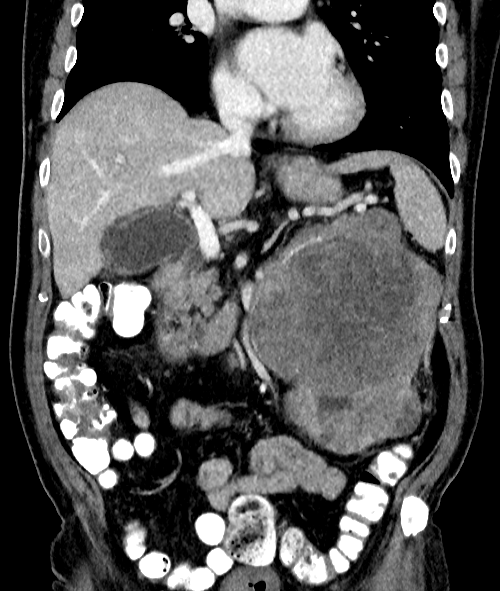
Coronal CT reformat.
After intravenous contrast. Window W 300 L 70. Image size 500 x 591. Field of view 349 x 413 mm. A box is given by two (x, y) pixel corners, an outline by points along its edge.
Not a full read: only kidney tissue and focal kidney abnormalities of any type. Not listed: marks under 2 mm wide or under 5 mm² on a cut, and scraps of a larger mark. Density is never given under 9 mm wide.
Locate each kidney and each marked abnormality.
The right kidney is not seen on this cut. No left kidney tissue is outlined on this cut, only the focal lesion.
Focal lesion of the left kidney, 175 mm, outline (376, 207) (387, 209) (394, 215) (401, 225) (399, 234) (401, 243) (420, 255) (427, 262) (428, 265) (440, 275) (441, 296) (435, 315) (429, 350) (426, 356) (423, 358) (413, 380) (413, 382) (416, 386) (420, 414) (420, 422) (417, 428) (411, 434) (405, 436) (386, 438) (380, 442) (368, 445) (353, 454) (341, 455) (334, 453) (317, 441) (303, 426) (295, 423) (291, 415) (286, 410) (283, 403) (283, 398) (285, 396) (285, 393) (293, 386) (291, 385) (284, 384) (271, 369) (265, 365) (264, 361) (256, 352) (247, 323) (247, 315) (256, 284) (263, 280) (263, 274) (261, 271) (258, 270) (265, 262) (278, 258) (279, 254) (291, 245) (296, 235) (311, 225) (320, 223) (330, 223) (344, 213) (365, 213) (369, 209); average density 50 HU.